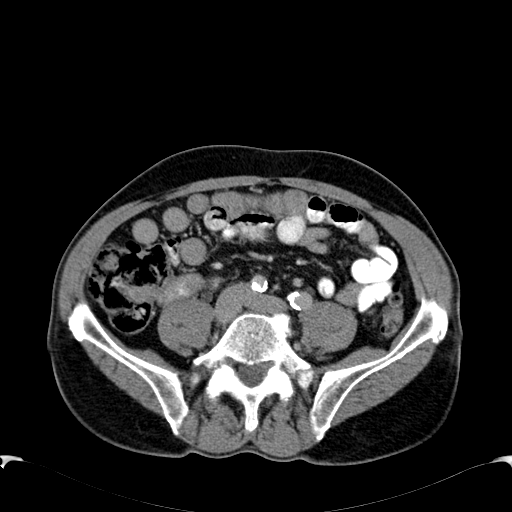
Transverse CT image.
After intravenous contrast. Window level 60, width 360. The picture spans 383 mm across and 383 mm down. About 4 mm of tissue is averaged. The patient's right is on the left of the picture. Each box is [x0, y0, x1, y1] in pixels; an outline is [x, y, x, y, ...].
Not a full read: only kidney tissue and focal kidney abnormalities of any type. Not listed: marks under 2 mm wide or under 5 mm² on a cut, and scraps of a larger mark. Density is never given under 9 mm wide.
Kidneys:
This slice is roughly 5 cm below the level of the kidneys and shows no kidney.